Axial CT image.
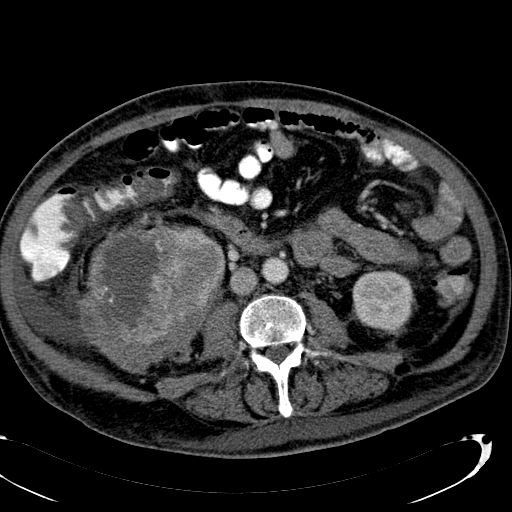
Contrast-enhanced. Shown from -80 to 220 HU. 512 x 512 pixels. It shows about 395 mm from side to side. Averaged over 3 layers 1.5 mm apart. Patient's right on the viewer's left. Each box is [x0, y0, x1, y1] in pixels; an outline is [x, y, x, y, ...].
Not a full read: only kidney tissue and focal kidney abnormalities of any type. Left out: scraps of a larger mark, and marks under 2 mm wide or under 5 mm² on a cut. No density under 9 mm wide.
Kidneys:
Right kidney [196, 228, 227, 258]. Left kidney tissue: outline [371, 272, 395, 272, 406, 277, 410, 281, 413, 294, 410, 318, 406, 323, 401, 327, 395, 329, 393, 332, 382, 331, 381, 329, 369, 327, 368, 325, 362, 323, 359, 320, 358, 316, 356, 315, 353, 298, 354, 286, 356, 281, 360, 277, 365, 275, 366, 273], cut through its lower third.
| Finding | Site and notes | Size | Density | Location |
|---|---|---|---|---|
| lesion, right kidney | - | 123 mm | average density 45 HU | outline [132, 221, 142, 221, 149, 230, 161, 225, 194, 229, 204, 235, 209, 240, 214, 242, 220, 248, 225, 262, 225, 274, 221, 285, 219, 303, 209, 319, 195, 332, 189, 346, 188, 360, 186, 362, 180, 362, 177, 357, 169, 358, 165, 361, 153, 365, 142, 376, 125, 373, 118, 368, 89, 340, 83, 331, 81, 325, 81, 305, 84, 298, 89, 271, 92, 265, 93, 253, 96, 247, 105, 236, 118, 228, 125, 227] |
No focal abnormality is marked in the left kidney on this image.